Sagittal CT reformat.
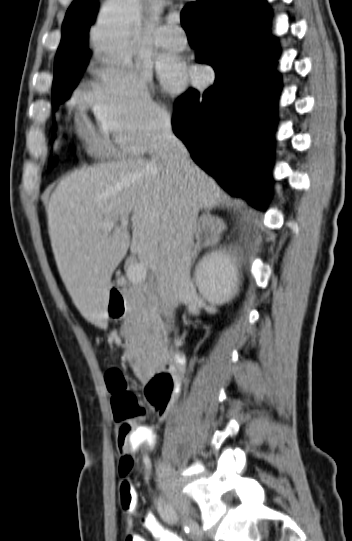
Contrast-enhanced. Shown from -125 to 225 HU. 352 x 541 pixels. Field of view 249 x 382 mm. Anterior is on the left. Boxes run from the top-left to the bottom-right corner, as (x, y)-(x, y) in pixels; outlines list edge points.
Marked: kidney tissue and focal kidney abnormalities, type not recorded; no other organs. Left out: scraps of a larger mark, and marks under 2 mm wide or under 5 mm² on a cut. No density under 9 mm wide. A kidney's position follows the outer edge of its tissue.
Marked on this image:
The right renal parenchyma is at (194, 245)-(243, 307).
The right kidney shows no marked abnormality here.